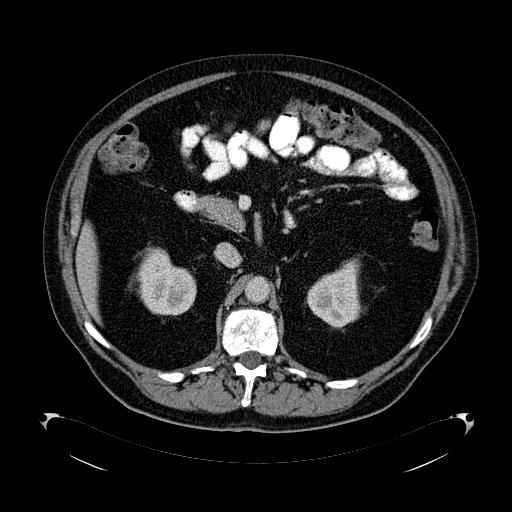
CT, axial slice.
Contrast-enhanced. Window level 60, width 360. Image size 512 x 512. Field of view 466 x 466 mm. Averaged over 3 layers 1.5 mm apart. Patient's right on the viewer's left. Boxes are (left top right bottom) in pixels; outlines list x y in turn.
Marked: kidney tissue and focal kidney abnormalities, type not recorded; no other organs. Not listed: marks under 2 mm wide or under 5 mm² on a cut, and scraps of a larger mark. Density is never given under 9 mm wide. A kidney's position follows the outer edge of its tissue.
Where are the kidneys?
Right kidney (137 247 198 317). The left renal parenchyma is at (305 259 362 329).
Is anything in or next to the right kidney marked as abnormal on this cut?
No. No focal lesion is recorded in the right kidney on this cut.
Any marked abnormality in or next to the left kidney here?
No. The left kidney shows no marked focal lesion here.